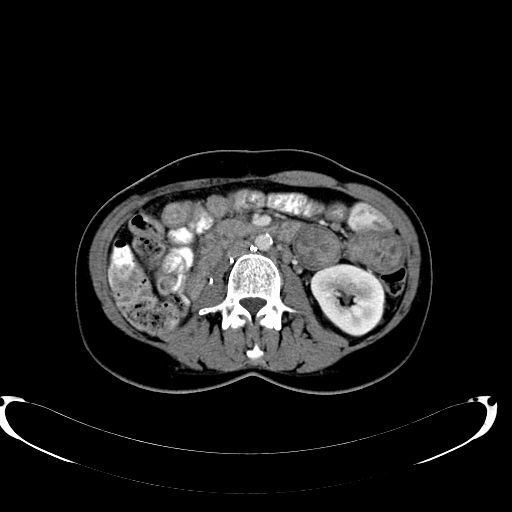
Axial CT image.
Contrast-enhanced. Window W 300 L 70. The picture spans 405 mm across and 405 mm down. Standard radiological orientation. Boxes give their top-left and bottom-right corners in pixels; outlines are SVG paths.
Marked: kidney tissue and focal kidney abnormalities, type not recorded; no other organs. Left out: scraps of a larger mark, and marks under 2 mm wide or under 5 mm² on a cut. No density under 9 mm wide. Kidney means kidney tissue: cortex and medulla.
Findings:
There is no right kidney. Left kidney tissue: outline M338 265H349L372 275L377 279L383 289L384 304L382 308V316L376 325L364 334L353 335L339 327L323 310L320 303L312 292L311 281L314 276L323 270H327Z.
No abnormality is recorded in the left kidney on this cut.